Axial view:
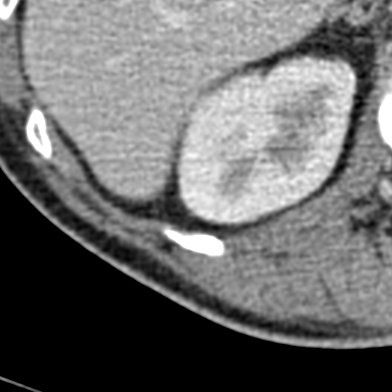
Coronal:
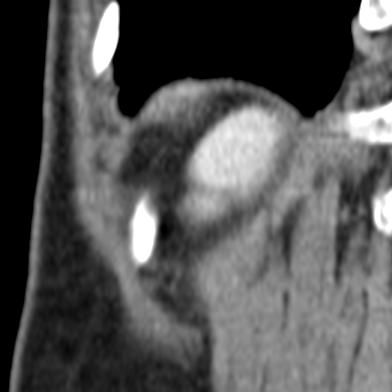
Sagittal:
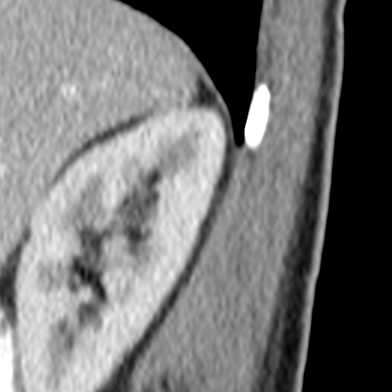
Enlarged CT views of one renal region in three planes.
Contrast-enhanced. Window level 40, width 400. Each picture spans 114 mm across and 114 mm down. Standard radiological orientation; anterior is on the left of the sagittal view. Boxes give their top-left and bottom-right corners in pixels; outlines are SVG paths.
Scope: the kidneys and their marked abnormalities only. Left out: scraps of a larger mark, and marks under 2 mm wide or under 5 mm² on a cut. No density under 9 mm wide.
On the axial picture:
Right kidney tissue: outline M294 58H328L332 61H340L350 68L356 80L353 111L350 114L347 129L344 132L341 152L332 159L323 185L316 192L277 213H272L253 222H245L242 225H214L193 216L183 191V130L186 127V121L192 109L201 100L205 99L210 91L237 73L249 67H257L268 72L285 61H290Z, at the level of its upper pole.
The right kidney shows no marked focal lesion here.
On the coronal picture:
Right kidney tissue: outline M244 107H263L280 114L282 119L281 156L270 167L267 177L261 182V187L257 192L248 195L229 209L221 211L211 223H201L193 219L189 211L181 208L182 198L190 193L193 188L189 182L187 166L203 141L204 135L210 129L219 126L231 113L237 112Z.
The right kidney shows no marked focal lesion here.
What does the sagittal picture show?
Right kidney tissue: outline M190 108H207L222 114L225 124V154L222 171L217 176L213 187L212 201L195 234L193 250L181 266L174 284L163 297L140 342L119 359L110 379L98 391H26L16 363L17 271L22 253L28 242L38 205L46 195L53 191V181L68 172L72 160L78 154L89 152L114 138L121 137L125 133L133 132L139 123L155 117L171 116L178 111Z.
No focal lesion is recorded in the right kidney on this cut.